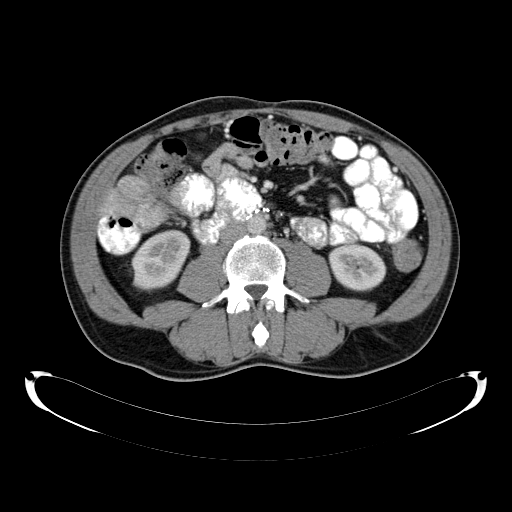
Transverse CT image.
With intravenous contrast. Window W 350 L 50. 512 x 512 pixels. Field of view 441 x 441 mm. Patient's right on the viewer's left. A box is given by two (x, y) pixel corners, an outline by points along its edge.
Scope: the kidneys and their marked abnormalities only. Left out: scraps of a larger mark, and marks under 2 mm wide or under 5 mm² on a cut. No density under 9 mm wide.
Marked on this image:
Right kidney tissue: (130, 229)-(192, 291), at the level of its lower pole. Left kidney (328, 243)-(387, 292), at the level of its lower pole.
The left kidney shows no marked focal abnormality here.